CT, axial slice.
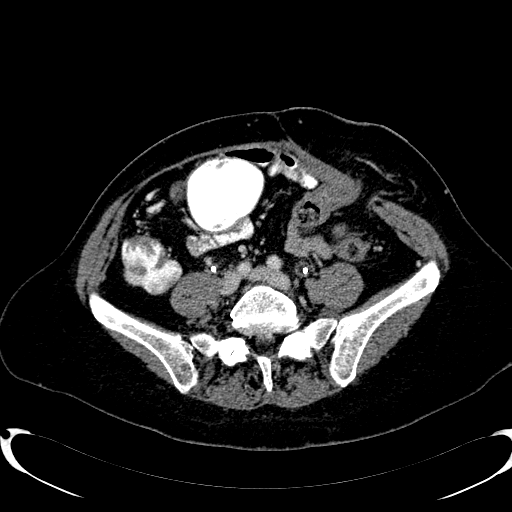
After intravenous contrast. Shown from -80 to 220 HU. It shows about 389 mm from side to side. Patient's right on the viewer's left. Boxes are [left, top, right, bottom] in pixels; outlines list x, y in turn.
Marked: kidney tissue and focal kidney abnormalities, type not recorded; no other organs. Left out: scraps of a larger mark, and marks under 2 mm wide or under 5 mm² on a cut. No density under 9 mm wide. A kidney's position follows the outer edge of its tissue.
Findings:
This slice is about 6 cm below the level of the kidneys and shows no kidney.